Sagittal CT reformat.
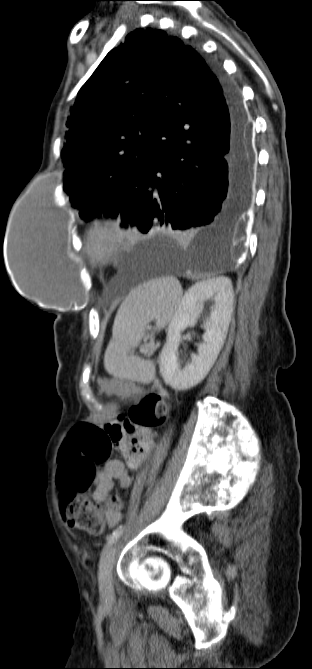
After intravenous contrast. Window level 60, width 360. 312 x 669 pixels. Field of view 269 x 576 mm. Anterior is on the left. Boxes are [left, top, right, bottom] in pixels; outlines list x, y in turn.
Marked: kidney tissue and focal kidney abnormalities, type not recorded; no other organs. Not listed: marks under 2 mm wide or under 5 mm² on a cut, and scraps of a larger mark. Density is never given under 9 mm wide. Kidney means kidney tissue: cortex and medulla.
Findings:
Left kidney tissue: [157, 273, 236, 394].